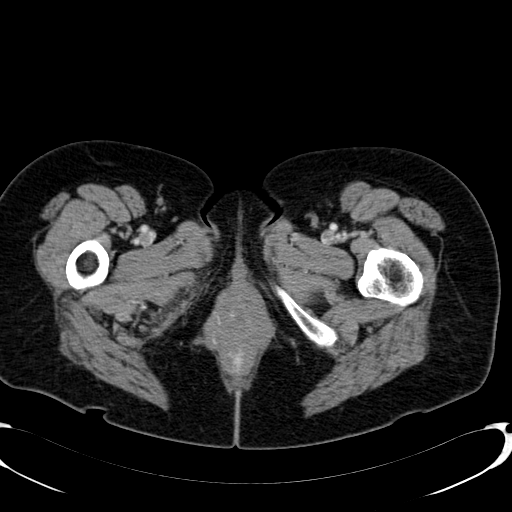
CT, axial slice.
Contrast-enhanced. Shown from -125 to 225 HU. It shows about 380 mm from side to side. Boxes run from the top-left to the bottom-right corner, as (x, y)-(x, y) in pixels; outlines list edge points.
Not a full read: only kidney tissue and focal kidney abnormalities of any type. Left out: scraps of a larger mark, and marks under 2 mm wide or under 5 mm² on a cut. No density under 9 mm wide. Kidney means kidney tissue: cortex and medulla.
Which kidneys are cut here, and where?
The slice lies below the level of the kidneys, by roughly 22 cm; no kidney tissue is cut.
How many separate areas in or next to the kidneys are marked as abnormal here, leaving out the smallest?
None.